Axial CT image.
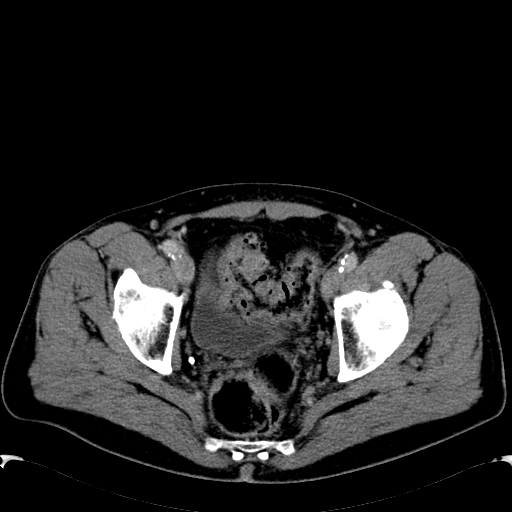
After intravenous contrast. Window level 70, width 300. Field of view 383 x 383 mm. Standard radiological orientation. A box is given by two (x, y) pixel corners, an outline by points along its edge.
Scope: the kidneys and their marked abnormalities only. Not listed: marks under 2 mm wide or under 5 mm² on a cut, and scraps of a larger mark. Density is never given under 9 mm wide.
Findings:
No kidney is on this slice, which lies about 15 cm below the level of the kidneys.